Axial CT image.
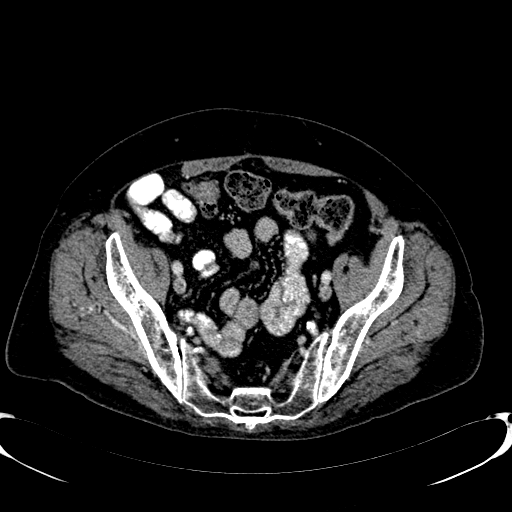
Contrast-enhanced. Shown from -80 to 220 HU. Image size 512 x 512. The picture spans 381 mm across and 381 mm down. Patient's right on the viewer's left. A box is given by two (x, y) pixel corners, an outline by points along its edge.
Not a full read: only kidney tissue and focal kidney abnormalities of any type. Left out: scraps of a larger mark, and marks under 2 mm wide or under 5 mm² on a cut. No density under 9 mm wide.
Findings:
The slice lies below the level of the kidney, by roughly 7 cm; no kidney tissue is cut.